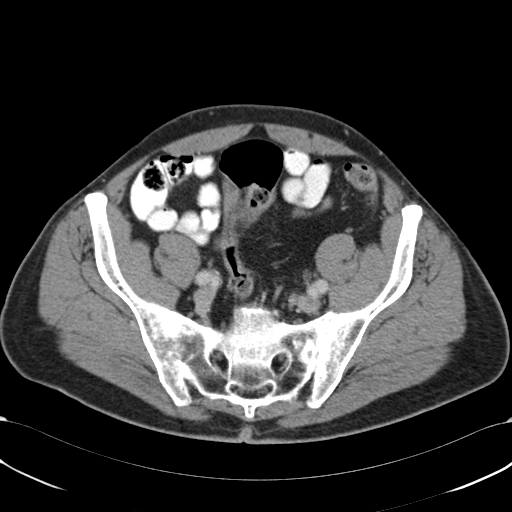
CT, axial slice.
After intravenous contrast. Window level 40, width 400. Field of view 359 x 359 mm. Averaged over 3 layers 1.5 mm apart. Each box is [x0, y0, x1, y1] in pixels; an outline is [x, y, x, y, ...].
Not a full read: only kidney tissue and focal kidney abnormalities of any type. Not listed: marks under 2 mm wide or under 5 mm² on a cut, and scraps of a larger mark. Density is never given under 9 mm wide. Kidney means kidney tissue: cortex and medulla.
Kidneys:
No kidney is on this slice, which lies about 8 cm below the level of the kidneys.